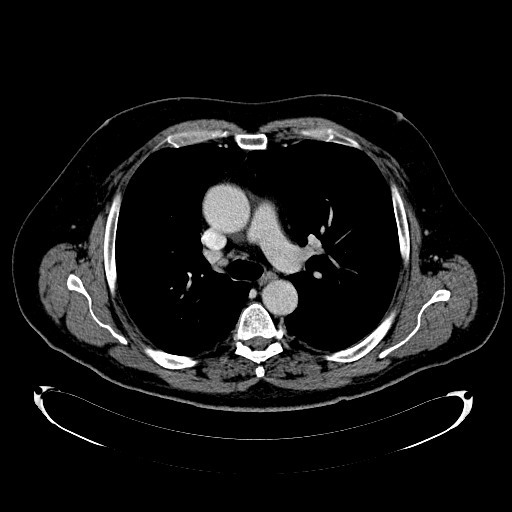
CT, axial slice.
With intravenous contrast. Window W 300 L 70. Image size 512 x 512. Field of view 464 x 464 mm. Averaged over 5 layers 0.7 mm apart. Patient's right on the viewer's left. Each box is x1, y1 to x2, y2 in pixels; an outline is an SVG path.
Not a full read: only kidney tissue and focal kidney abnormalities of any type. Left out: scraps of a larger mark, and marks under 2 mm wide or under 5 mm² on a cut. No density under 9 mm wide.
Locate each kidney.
This slice is roughly 18 cm above the level of the kidneys and shows no kidney.
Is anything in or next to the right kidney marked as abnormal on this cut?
No.
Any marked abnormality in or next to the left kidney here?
No.